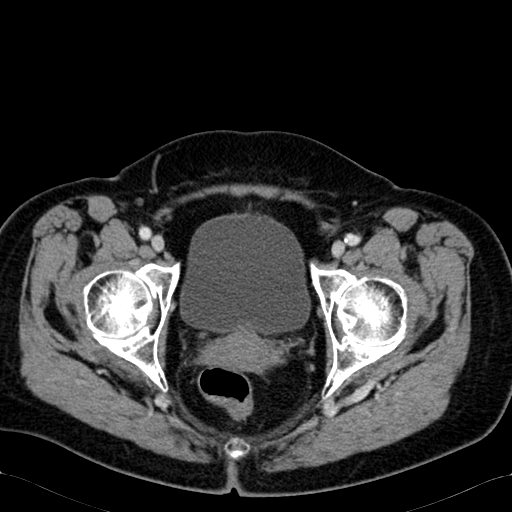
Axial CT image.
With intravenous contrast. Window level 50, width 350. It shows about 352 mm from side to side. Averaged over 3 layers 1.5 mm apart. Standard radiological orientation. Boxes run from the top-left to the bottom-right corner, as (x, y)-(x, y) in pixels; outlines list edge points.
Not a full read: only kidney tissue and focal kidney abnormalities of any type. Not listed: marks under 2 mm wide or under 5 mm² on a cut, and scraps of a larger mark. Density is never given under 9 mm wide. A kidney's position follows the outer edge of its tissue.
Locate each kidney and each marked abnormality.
No kidney is on this slice, which lies roughly 15 cm below the level of the kidney.